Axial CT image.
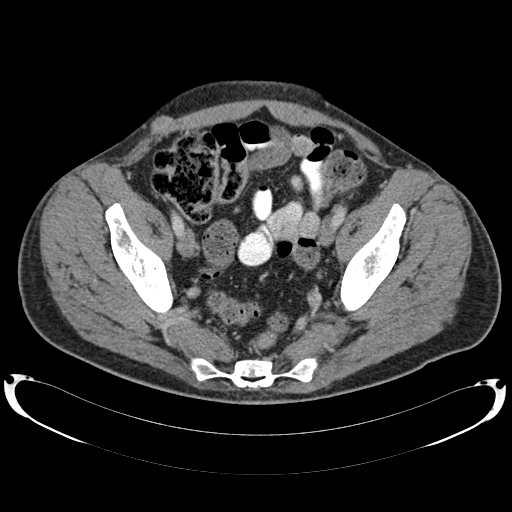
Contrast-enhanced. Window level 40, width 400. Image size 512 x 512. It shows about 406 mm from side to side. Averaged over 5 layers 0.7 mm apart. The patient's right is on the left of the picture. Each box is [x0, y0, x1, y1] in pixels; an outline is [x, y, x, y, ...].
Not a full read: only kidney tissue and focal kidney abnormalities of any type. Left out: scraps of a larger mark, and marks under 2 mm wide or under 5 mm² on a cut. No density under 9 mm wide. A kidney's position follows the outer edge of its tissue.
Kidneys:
The slice lies below the level of the kidneys, by about 13 cm; no kidney tissue is cut.